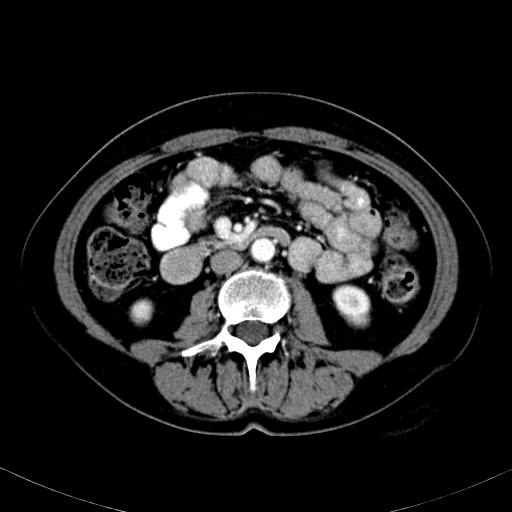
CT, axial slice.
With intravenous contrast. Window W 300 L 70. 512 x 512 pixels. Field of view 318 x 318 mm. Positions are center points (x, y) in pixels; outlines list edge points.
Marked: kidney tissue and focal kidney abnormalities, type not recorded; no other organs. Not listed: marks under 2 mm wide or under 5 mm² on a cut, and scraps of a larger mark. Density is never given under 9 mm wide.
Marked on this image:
Right kidney tissue: outline (143, 300) (148, 301) (151, 304) (151, 316) (146, 321) (137, 321) (131, 315) (132, 307) (135, 303), at the level of its lower pole. Left kidney tissue: outline (345, 285) (354, 285) (360, 288) (369, 297) (371, 309) (366, 316) (368, 318) (367, 323) (362, 325) (353, 325) (346, 316) (342, 315) (339, 312) (336, 307) (334, 301) (334, 291) (338, 287), cut through its lower pole.
No abnormality is recorded in either kidney on this cut.